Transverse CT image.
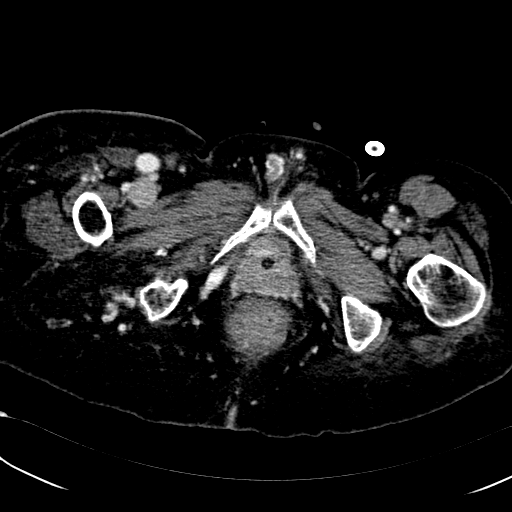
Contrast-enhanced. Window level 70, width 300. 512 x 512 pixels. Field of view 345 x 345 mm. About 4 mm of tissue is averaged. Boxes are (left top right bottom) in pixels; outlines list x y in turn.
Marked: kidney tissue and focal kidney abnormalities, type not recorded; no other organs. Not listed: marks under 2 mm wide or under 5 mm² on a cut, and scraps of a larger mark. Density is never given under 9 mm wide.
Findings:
The slice lies below the level of the kidney, by roughly 22 cm; no kidney tissue is cut.